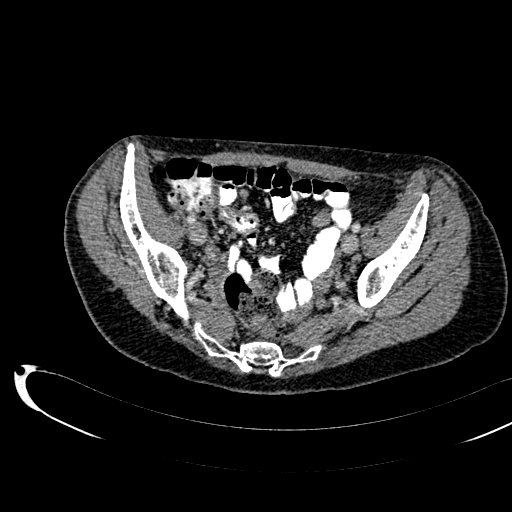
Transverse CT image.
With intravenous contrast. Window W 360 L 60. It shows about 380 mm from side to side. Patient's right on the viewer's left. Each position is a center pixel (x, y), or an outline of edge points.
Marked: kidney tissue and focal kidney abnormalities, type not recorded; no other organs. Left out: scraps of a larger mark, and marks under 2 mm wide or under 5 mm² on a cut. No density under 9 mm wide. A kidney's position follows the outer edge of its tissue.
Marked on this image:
The slice lies below the level of the kidneys, by roughly 13 cm; no kidney tissue is cut.